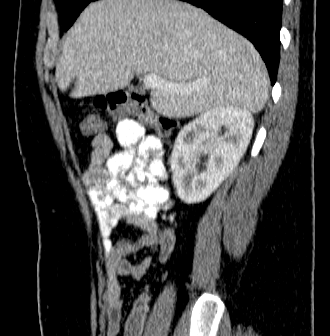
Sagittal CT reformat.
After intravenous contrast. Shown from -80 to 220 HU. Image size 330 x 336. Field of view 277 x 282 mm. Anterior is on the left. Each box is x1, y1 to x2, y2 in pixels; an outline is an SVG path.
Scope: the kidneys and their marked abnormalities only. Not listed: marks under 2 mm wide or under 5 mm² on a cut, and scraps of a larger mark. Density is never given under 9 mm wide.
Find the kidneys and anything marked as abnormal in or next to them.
Right kidney tissue: x1=168 y1=105 x2=256 y2=206.
No abnormality is recorded in the right kidney on this cut.